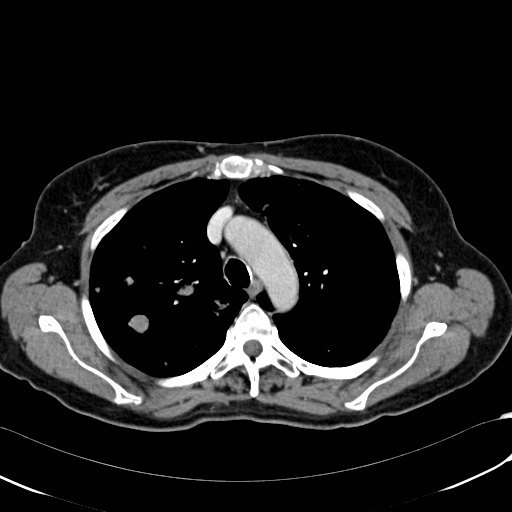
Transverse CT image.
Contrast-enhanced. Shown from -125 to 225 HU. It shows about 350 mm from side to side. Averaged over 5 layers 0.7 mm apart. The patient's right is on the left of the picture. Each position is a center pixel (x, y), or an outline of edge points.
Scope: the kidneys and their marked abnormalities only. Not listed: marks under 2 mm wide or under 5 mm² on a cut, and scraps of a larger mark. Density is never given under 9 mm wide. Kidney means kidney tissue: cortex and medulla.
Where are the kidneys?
No kidney is on this slice, which lies about 20 cm above the level of the kidneys.
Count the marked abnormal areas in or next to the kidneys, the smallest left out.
None.